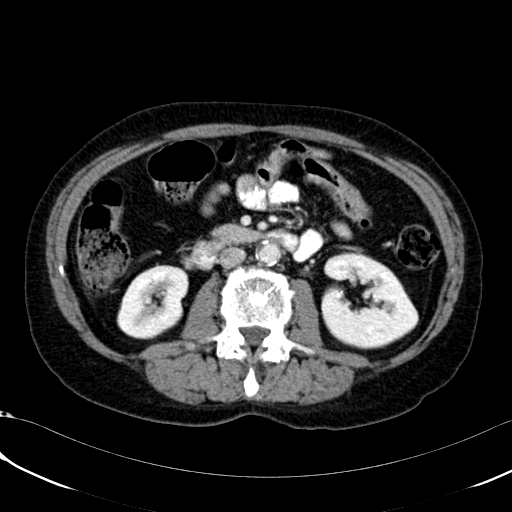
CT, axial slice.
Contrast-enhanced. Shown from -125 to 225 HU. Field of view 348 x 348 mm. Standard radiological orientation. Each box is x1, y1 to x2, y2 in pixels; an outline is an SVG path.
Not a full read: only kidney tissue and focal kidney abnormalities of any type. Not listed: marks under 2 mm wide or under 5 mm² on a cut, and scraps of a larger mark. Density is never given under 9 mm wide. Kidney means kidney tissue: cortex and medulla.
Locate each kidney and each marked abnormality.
Right kidney tissue: x1=115 y1=264 x2=190 y2=340, at the level of its lower third. Left kidney tissue: x1=319 y1=253 x2=421 y2=349, cut through its middle third.
No focal abnormality is marked in either kidney on this image.